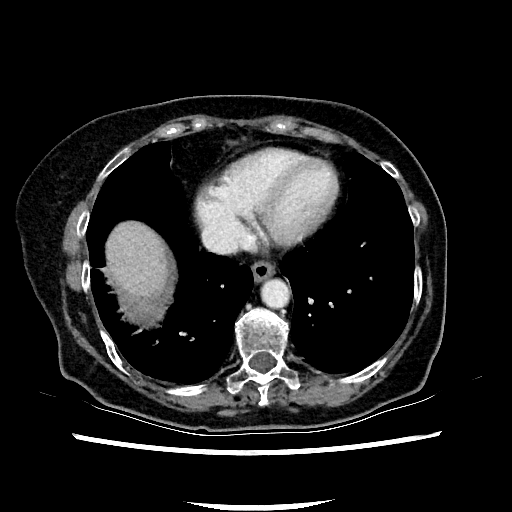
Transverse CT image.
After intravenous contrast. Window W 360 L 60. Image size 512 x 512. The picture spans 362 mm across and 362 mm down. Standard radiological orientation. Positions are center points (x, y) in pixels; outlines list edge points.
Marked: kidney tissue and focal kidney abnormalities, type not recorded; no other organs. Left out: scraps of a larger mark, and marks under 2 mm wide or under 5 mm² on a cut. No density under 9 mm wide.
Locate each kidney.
No kidney is on this slice, which lies about 7 cm above the level of the kidneys.
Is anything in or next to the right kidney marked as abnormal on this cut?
No.
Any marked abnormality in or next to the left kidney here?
No.